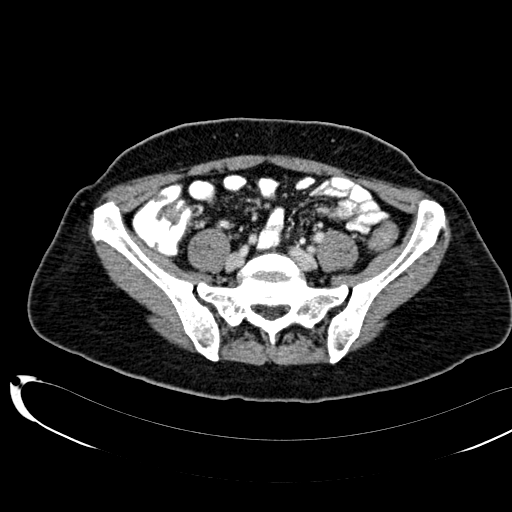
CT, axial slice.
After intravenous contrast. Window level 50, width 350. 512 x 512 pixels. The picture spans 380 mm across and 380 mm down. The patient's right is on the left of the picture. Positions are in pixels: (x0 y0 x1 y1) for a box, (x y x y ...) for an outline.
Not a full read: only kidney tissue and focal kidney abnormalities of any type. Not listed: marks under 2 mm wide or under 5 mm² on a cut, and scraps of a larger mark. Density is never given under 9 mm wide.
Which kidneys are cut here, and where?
This slice is roughly 6 cm below the level of the kidneys and shows no kidney.
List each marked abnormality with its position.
None.